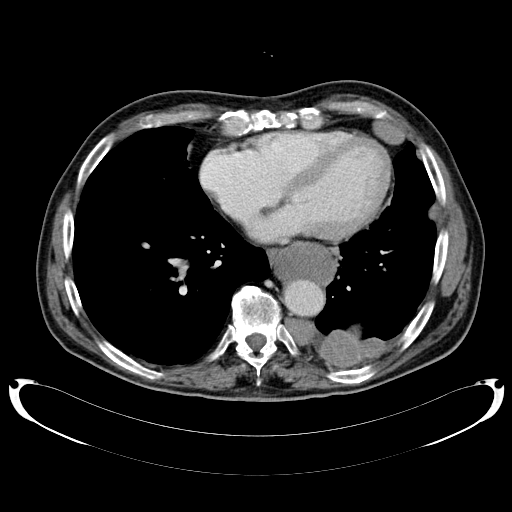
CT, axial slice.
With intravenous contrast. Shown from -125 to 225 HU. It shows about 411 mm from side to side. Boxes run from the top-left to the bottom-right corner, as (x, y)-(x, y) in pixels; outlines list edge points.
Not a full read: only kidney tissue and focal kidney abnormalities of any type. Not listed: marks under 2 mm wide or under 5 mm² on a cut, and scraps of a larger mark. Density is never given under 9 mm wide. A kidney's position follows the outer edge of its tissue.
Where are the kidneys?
The slice lies above the level of the kidneys, by roughly 9 cm; no kidney tissue is cut.
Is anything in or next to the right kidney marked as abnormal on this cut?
No.
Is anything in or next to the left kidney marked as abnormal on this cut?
No.